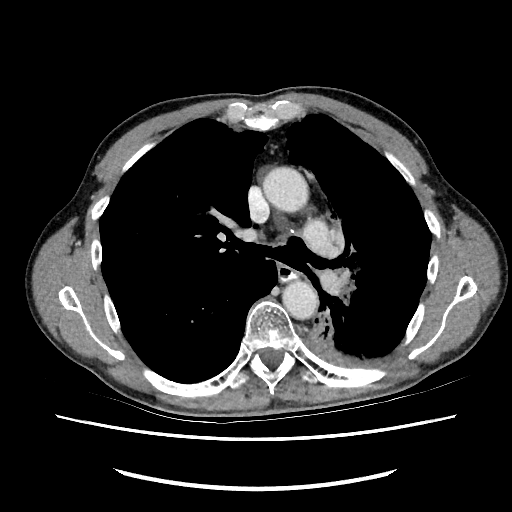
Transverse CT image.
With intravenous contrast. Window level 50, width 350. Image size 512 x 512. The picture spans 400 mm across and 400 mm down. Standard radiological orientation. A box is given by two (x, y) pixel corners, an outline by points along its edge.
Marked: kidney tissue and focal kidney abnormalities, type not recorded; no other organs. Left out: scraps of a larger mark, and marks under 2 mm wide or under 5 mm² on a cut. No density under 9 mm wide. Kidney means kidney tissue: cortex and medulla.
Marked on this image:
No kidney is on this slice, which lies about 17 cm above the level of the kidneys.